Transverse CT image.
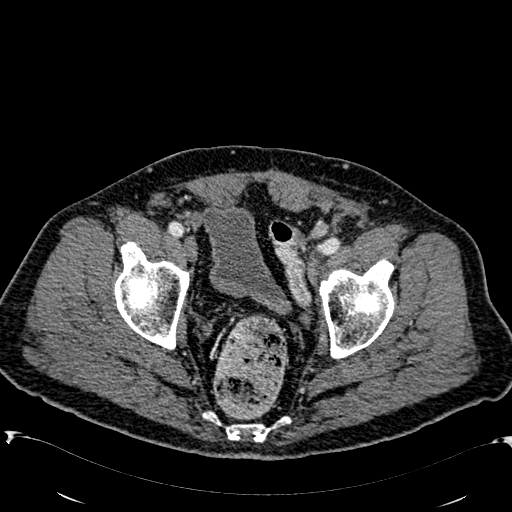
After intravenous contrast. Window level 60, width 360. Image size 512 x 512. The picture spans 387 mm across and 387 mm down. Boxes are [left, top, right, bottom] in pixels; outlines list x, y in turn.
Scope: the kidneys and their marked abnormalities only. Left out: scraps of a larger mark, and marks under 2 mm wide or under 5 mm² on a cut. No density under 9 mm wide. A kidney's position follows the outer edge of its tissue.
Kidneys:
No kidney is on this slice, which lies roughly 15 cm below the level of the kidneys.